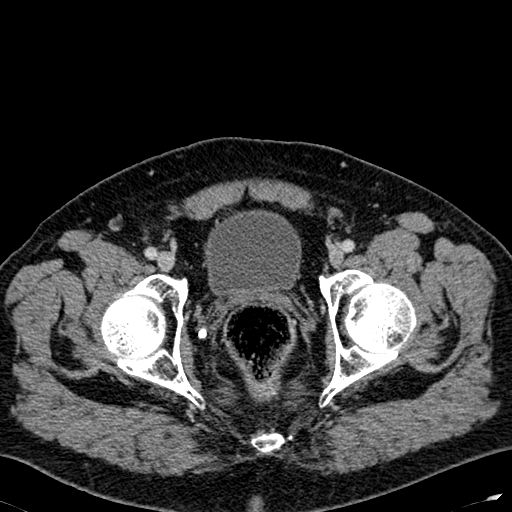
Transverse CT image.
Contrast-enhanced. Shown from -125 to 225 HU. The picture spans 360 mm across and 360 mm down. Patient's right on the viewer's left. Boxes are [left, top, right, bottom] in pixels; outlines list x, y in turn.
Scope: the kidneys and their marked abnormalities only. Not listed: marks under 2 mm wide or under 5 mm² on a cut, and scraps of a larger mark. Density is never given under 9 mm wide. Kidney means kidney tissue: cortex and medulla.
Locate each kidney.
No kidney is on this slice, which lies about 18 cm below the level of the kidneys.
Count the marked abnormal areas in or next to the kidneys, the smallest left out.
None.